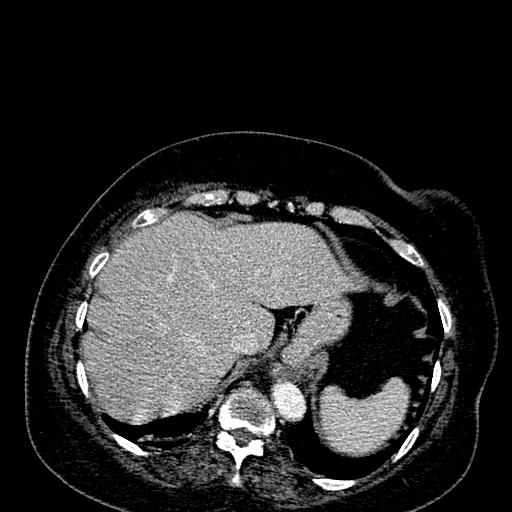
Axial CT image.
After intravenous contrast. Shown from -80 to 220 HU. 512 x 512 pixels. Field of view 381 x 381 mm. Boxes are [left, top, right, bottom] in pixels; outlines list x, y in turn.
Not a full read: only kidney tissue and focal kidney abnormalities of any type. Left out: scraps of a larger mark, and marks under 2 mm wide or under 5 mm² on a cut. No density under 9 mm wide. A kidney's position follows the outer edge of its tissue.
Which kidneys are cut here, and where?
This slice is less than 3 cm above the level of the kidneys and shows no kidney.
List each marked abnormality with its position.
None.